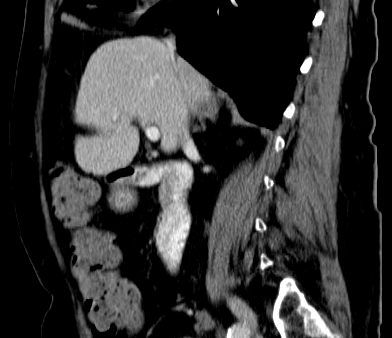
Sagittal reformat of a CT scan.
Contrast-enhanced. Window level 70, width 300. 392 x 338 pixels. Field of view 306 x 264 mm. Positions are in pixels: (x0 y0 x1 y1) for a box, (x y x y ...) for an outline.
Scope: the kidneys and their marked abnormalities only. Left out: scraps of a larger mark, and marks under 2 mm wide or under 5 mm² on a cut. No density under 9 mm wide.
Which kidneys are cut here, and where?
No right kidney tissue is outlined on this cut, only the lesion.
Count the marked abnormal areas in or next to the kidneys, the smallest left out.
One.
- Right renal lesion, at (236 138 244 146); only its edge is cut here.